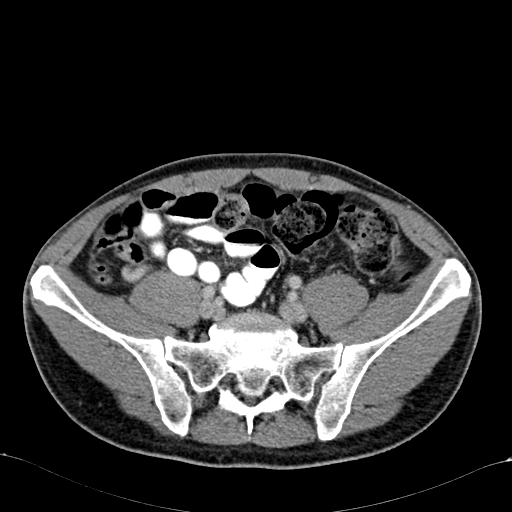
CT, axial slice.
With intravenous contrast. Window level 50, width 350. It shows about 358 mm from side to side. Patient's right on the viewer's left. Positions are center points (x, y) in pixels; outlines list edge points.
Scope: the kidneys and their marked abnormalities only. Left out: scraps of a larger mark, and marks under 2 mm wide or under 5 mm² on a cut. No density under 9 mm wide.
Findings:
The slice lies below the level of the kidney, by roughly 6 cm; no kidney tissue is cut.